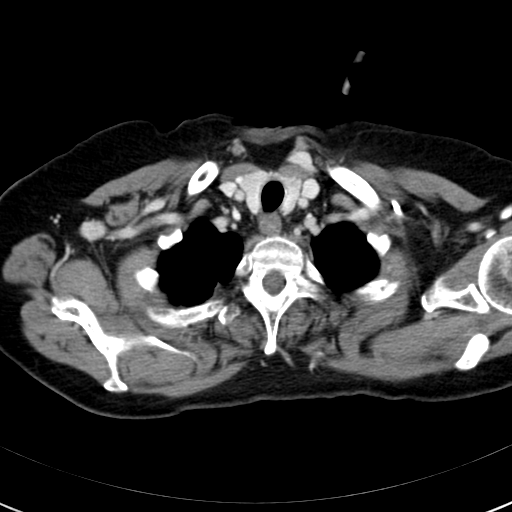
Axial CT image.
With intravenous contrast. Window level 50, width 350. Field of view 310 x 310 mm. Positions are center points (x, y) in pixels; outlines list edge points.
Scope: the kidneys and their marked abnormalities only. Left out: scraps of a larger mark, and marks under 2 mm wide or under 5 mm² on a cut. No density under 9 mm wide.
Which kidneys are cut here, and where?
This slice is about 23 cm above the level of the kidneys and shows no kidney.
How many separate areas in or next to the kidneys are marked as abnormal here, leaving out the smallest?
None.